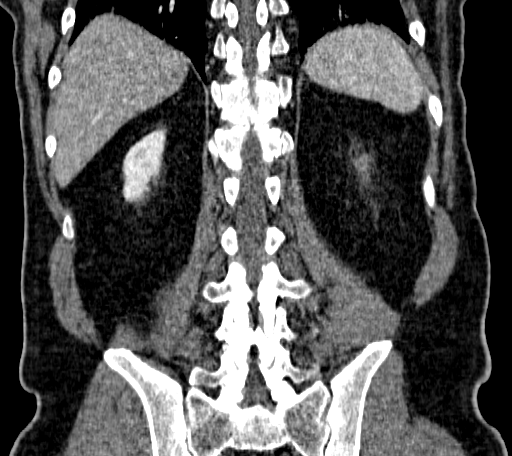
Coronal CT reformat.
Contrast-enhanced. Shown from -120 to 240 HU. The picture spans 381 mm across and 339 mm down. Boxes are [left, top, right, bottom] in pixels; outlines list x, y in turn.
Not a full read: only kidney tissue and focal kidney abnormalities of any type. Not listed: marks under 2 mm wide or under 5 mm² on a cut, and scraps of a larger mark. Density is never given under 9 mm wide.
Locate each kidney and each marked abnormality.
Right kidney tissue: outline [158, 131, 162, 131, 164, 133, 164, 151, 163, 157, 160, 162, 159, 173, 157, 177, 149, 185, 144, 195, 139, 200, 130, 202, 126, 199, 124, 194, 125, 157, 132, 147, 136, 145, 139, 141, 141, 141, 145, 137, 148, 137, 152, 133, 156, 133]. The left renal parenchyma is at [356, 155, 369, 171].
No lesion is recorded in either kidney on this cut.